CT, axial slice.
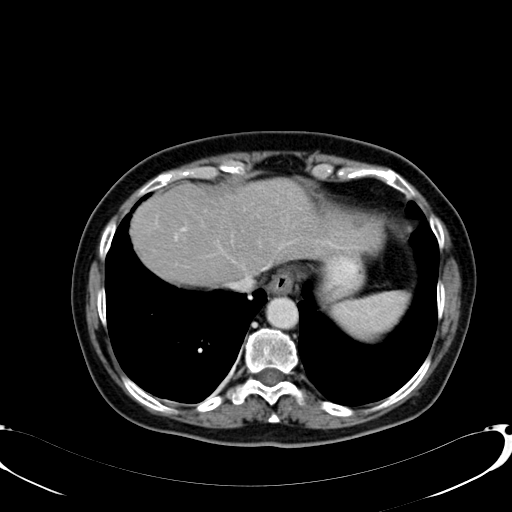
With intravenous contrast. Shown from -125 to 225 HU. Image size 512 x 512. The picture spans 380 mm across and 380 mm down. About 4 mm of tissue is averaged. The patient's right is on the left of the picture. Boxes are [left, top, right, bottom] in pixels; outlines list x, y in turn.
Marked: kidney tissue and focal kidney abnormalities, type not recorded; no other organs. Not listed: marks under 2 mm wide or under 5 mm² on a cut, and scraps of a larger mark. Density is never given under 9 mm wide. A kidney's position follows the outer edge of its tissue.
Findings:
The slice lies above the level of the kidneys, by roughly 5 cm; no kidney tissue is cut.